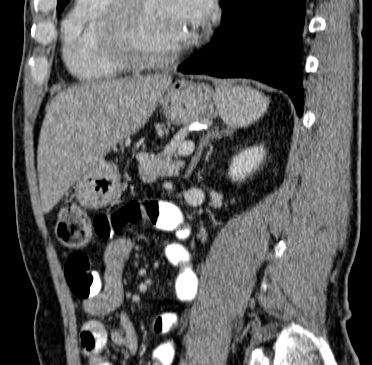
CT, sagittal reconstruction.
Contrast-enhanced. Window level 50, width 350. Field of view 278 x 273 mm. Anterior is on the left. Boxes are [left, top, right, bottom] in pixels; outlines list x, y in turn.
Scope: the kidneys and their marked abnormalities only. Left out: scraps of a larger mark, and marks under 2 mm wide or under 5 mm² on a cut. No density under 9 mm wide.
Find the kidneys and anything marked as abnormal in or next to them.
Left kidney [227, 144, 268, 182].
No focal abnormality is marked in the left kidney on this image.